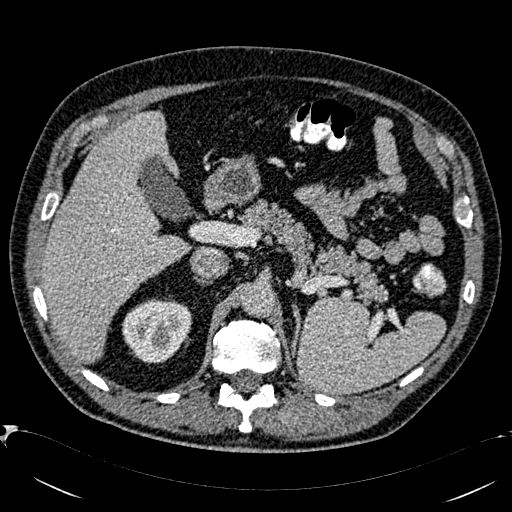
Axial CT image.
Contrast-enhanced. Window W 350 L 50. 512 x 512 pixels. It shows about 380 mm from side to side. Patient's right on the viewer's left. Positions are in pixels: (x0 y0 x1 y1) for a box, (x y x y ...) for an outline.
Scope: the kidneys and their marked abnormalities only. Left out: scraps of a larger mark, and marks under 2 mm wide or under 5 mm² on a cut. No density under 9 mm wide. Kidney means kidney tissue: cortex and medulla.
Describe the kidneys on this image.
Right kidney tissue: outline (151 300 159 300 160 302 175 303 176 305 185 306 190 311 191 315 190 330 186 336 185 341 179 347 177 352 173 354 170 358 159 363 149 363 137 357 135 351 125 341 124 337 124 322 127 315 137 306 143 305 144 303 150 302), cut through its upper pole. No left kidney on this image.
No abnormality is recorded in the right kidney on this cut.